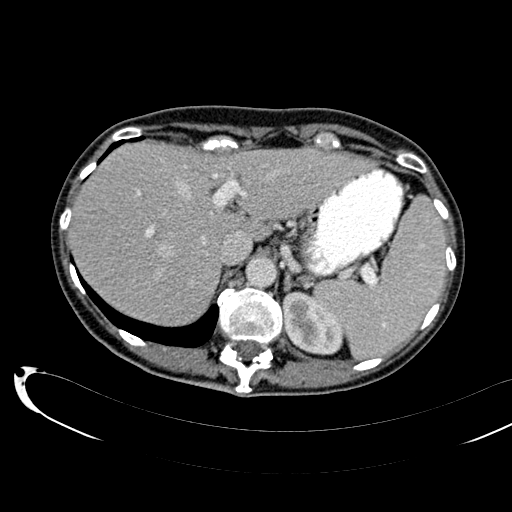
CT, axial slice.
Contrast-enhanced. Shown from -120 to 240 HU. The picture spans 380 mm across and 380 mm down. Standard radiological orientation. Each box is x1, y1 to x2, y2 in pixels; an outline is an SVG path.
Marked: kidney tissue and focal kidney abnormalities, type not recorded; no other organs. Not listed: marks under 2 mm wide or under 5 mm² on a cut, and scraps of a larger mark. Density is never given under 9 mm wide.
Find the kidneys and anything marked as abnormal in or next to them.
The right kidney is not seen on this cut. Left kidney tissue: outline M292 292H302L303 294L309 295L316 302L320 303L324 308L329 310L339 320V326L342 333V344L341 348L337 352L326 355L306 352L305 350L298 348L292 342V339L289 338L285 331L283 300L288 294H291Z; the slice crosses its upper pole.
No focal abnormality is marked in the left kidney on this image.